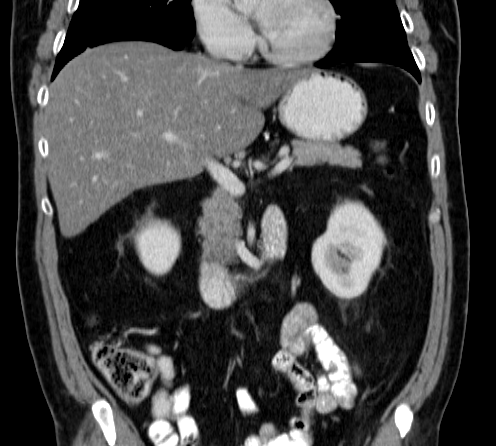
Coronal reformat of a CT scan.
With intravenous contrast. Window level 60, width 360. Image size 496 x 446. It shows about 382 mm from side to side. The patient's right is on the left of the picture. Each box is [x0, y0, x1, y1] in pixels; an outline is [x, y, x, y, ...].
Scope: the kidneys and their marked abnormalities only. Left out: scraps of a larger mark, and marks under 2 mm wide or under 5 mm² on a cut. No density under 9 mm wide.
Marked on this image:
Right kidney tissue: outline [152, 220, 159, 220, 174, 226, 177, 229, 180, 243, 182, 247, 178, 252, 176, 260, 170, 271, 165, 274, 152, 274, 146, 269, 141, 261, 137, 249, 137, 243, 135, 241, 144, 227]. Left kidney tissue: outline [343, 203, 359, 203, 363, 205, 369, 211, 369, 215, 377, 223, 382, 235, 381, 242, 383, 246, 379, 261, 374, 269, 374, 273, 362, 294, 355, 298, 340, 298, 330, 290, 324, 284, 314, 267, 314, 262, 312, 258, 316, 241, 326, 231, 329, 220, 335, 209].
No abnormality is recorded in either kidney on this cut.